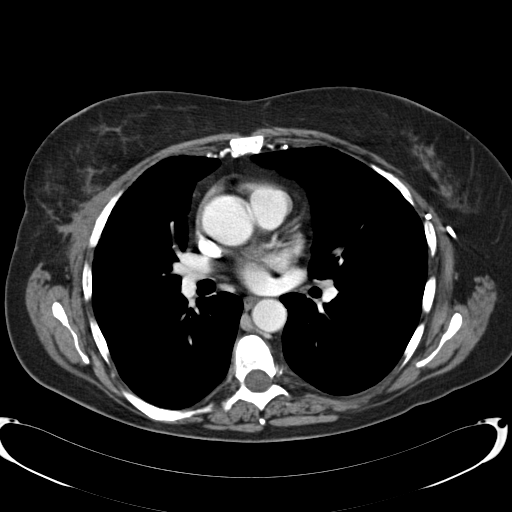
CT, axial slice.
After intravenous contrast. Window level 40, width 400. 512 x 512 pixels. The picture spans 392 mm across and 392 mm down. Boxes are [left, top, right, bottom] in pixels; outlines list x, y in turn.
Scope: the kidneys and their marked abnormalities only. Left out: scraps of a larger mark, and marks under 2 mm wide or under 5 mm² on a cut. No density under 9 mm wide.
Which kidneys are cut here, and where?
The slice lies above the level of the kidneys, by roughly 15 cm; no kidney tissue is cut.
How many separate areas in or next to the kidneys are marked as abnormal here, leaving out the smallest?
None.